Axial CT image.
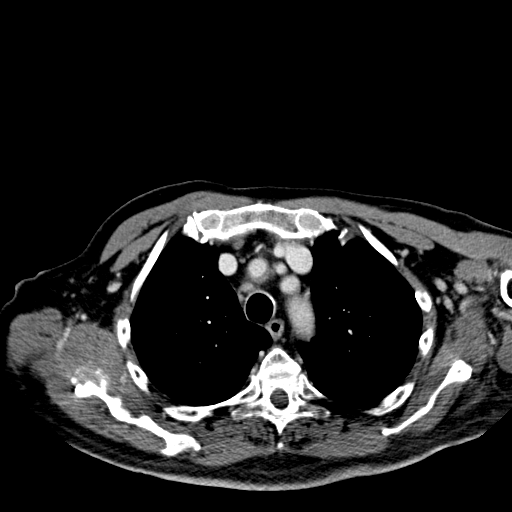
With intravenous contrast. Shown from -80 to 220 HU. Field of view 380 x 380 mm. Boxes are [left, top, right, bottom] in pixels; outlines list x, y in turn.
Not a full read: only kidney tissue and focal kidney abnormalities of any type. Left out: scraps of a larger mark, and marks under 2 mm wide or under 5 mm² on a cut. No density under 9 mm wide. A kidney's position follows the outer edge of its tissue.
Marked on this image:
The slice lies above the level of the kidney, by roughly 22 cm; no kidney tissue is cut.